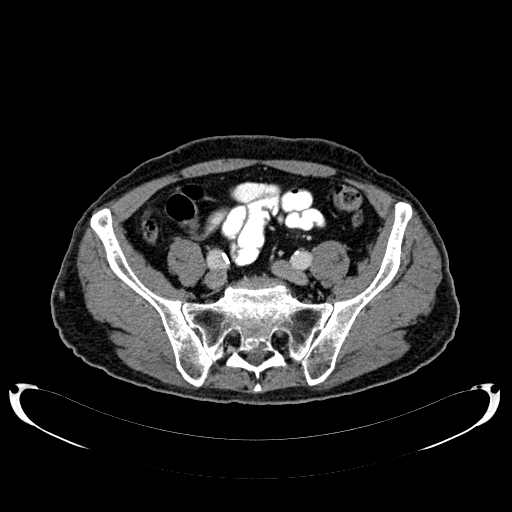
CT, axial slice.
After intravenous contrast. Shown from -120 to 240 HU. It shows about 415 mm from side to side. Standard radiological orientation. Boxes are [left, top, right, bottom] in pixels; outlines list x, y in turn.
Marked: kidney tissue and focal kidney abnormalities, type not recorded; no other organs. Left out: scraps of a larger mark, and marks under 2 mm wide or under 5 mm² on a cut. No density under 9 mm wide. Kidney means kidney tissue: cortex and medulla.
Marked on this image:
No kidney is on this slice, which lies roughly 9 cm below the level of the kidneys.